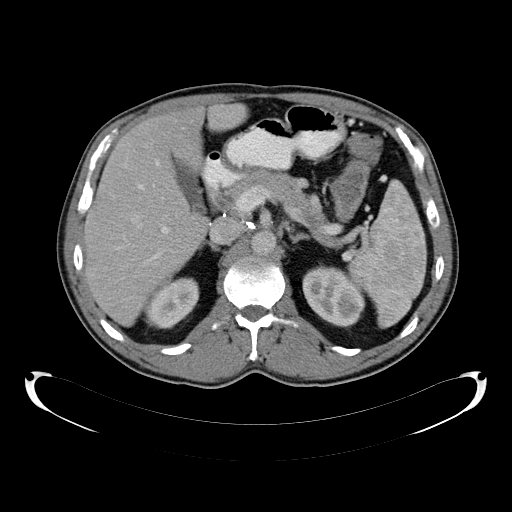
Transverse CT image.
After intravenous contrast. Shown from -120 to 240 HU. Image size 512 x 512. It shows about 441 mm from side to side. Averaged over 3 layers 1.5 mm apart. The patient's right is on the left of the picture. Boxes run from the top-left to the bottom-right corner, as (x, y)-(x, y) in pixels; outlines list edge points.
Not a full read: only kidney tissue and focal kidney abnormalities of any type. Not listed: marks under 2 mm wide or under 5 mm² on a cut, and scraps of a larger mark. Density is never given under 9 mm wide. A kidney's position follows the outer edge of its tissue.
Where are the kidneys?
Right kidney tissue: outline (180, 279) (193, 279) (199, 286) (199, 300) (197, 301) (193, 310) (180, 322) (171, 327) (158, 326) (147, 322) (146, 310) (149, 307) (149, 304) (153, 296) (165, 284), at the level of its upper third. Left kidney tissue: outline (317, 267) (332, 267) (339, 269) (340, 271) (344, 272) (351, 279) (352, 282) (360, 289) (363, 300) (365, 301) (365, 308) (361, 310) (358, 322) (349, 326) (334, 325) (320, 317) (310, 307) (304, 295) (303, 279) (305, 274) (311, 269); the slice crosses its upper third.
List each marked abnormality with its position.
- The left kidney has a focal abnormality of 6 x 6 mm, posterolateral part, at (359, 309)-(368, 318).